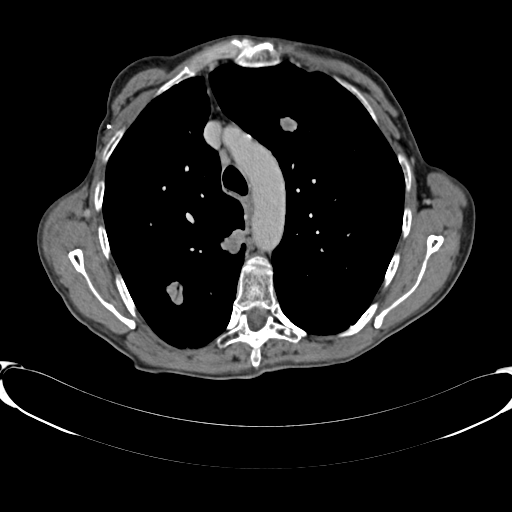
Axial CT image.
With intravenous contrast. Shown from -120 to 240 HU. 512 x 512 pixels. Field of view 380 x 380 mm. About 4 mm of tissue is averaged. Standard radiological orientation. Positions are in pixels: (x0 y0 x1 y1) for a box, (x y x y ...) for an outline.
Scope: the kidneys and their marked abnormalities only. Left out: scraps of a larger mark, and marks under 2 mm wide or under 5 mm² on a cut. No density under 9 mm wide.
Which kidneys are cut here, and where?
This slice is about 15 cm above the level of the kidneys and shows no kidney.
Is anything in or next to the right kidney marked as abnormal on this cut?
No.
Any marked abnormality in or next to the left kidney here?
No.